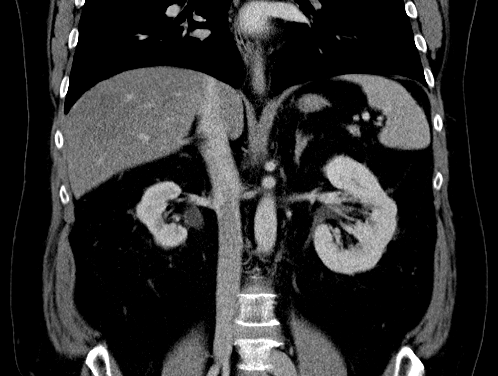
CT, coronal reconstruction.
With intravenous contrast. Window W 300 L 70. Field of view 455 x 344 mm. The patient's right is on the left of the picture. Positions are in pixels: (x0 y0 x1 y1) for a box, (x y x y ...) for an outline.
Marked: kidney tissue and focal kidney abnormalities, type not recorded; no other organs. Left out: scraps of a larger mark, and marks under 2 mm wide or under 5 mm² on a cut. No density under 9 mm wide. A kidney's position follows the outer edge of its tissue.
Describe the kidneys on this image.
Right kidney tissue: outline (161 182 173 182 181 187 181 194 178 197 169 199 167 201 167 206 161 212 163 218 170 224 182 224 187 230 186 239 182 243 173 247 161 247 136 215 137 205 142 200 145 190 149 186). Left kidney tissue: outline (332 157 350 158 365 165 380 182 384 191 390 197 393 198 397 204 398 210 396 215 396 229 394 237 385 247 385 253 374 267 374 269 366 270 355 274 337 273 329 270 319 259 315 251 314 234 318 226 327 225 330 228 330 232 338 245 341 248 346 248 357 243 358 241 350 233 346 232 343 228 350 227 355 223 363 223 367 218 367 217 362 211 362 206 357 202 349 202 349 196 343 195 342 192 328 180 324 171 324 166).
No focal lesion is recorded in either kidney on this cut.